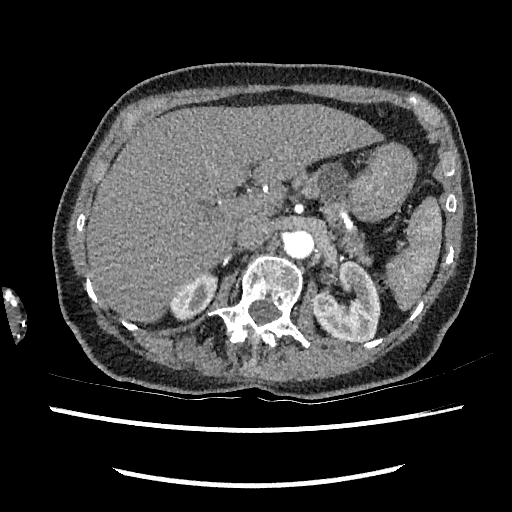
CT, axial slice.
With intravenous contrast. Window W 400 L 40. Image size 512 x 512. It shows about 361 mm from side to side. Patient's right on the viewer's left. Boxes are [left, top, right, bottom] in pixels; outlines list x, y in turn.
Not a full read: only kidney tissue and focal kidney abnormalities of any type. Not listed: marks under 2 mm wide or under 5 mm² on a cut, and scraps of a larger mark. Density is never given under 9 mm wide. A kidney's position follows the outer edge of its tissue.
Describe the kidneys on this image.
Right kidney tissue: [169, 274, 219, 320]; the slice crosses its upper third. Left kidney tissue: [311, 259, 382, 344], cut through its middle third.
No abnormality is recorded in either kidney on this cut.